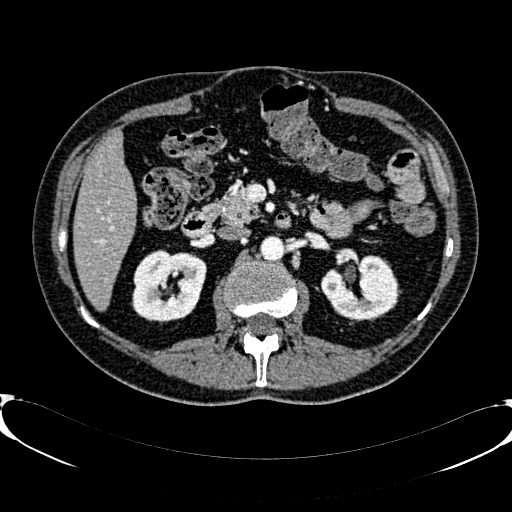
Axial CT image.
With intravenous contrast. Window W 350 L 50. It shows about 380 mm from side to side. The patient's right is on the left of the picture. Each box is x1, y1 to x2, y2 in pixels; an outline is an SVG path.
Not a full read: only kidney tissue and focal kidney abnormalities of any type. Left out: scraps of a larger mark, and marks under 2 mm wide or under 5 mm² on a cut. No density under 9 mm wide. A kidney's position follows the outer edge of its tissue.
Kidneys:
Right kidney tissue: x1=131 y1=250 x2=208 y2=323. Left kidney x1=320 y1=254 x2=399 y2=321, at the level of its mid portion.
No focal abnormality is marked in either kidney on this image.